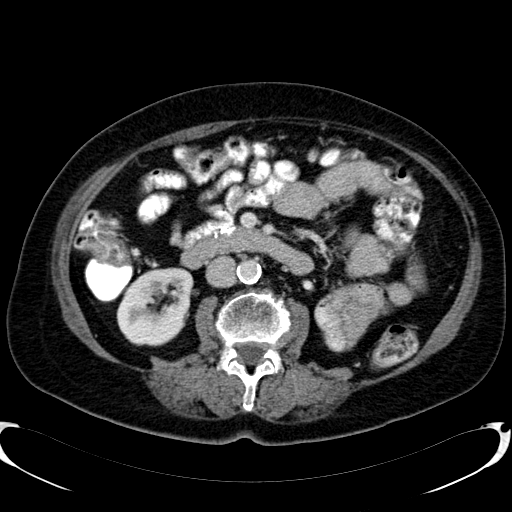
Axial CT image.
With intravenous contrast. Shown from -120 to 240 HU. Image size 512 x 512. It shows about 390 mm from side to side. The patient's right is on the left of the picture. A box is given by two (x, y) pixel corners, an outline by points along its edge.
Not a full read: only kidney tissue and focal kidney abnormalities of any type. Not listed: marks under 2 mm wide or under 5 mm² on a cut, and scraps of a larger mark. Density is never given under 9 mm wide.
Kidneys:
Right kidney tissue: (116, 266)-(195, 347). The left renal fossa holds no kidney.